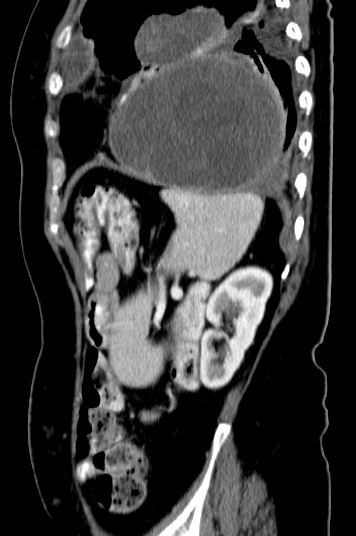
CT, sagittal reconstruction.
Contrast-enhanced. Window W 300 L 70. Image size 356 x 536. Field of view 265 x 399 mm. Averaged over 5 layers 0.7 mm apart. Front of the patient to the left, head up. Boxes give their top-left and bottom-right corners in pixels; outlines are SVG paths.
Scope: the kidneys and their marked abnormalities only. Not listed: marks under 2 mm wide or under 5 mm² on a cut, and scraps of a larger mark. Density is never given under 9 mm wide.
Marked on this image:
Left kidney tissue: x1=198 y1=265 x2=276 y2=391.
The left kidney shows no marked focal abnormality here.